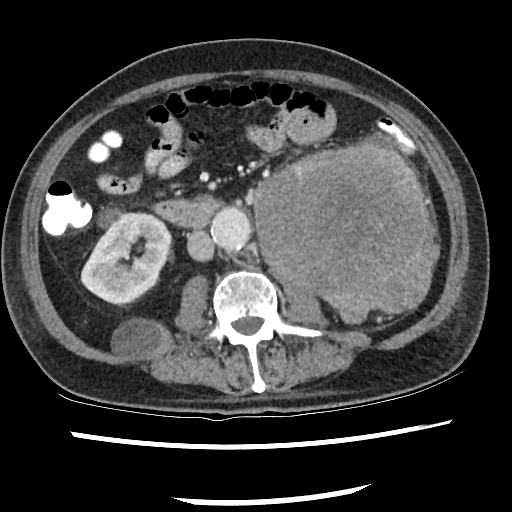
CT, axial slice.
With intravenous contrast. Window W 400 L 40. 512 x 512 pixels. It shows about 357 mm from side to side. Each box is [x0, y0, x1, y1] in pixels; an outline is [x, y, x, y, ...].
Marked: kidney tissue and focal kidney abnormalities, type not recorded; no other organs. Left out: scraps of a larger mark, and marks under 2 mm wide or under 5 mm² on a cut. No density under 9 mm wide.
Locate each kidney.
Right kidney tissue: outline [123, 214, 144, 214, 157, 219, 169, 232, 171, 237, 171, 244, 168, 258, 159, 272, 159, 280, 156, 286, 139, 300, 125, 305, 118, 305, 103, 300, 96, 294, 88, 290, 81, 281, 81, 273, 86, 262, 92, 254, 96, 244, 106, 230, 108, 230, 114, 223, 117, 222]. No left kidney tissue is outlined on this cut, only the focal abnormality.
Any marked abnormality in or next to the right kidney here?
Yes. 19 mm focal abnormality of the right kidney, anterior part, at [96, 207, 124, 231]; attenuation near 30 HU, hypodense to the adjacent parenchyma (150 HU).
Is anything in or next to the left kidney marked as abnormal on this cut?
Yes. Focal abnormality of the left kidney, 139 mm, outline [371, 136, 383, 136, 399, 145, 405, 157, 415, 169, 427, 196, 430, 210, 436, 226, 438, 242, 437, 261, 428, 284, 425, 296, 417, 307, 408, 311, 404, 311, 402, 313, 371, 311, 368, 313, 366, 319, 363, 322, 364, 323, 350, 324, 344, 321, 342, 315, 336, 307, 329, 302, 319, 299, 319, 297, 309, 295, 295, 288, 284, 286, 280, 282, 272, 270, 259, 241, 258, 230, 255, 220, 255, 203, 258, 188, 264, 179, 268, 176, 281, 169, 293, 165, 311, 153, 323, 152, 327, 150, 352, 149, 360, 146, 366, 139]; average density 55 HU.